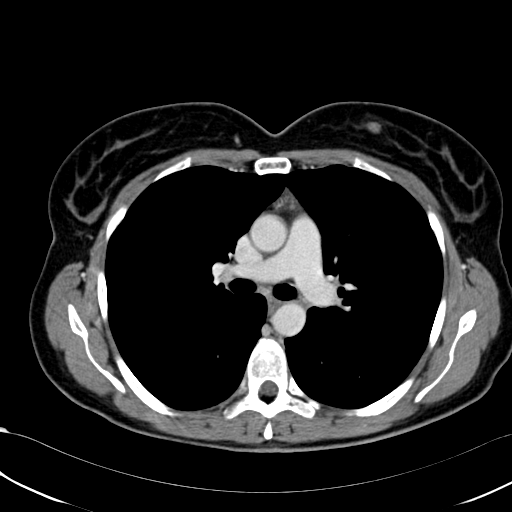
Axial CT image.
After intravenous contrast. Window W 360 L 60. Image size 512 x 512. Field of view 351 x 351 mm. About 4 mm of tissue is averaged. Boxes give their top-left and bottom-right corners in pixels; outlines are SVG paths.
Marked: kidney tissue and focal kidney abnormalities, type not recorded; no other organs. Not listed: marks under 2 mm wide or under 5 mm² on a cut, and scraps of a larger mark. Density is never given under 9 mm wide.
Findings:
No kidney is on this slice, which lies roughly 14 cm above the level of the kidneys.